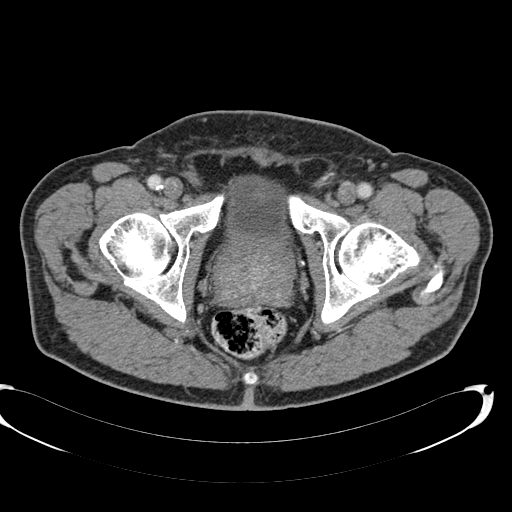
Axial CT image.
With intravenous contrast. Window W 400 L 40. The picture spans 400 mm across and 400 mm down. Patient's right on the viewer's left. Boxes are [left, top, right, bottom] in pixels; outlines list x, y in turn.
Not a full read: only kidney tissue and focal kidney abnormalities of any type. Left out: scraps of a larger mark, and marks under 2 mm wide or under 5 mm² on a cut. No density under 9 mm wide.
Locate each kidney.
The slice lies below the level of the kidney, by roughly 17 cm; no kidney tissue is cut.
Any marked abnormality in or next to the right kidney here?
No.
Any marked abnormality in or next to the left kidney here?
No.